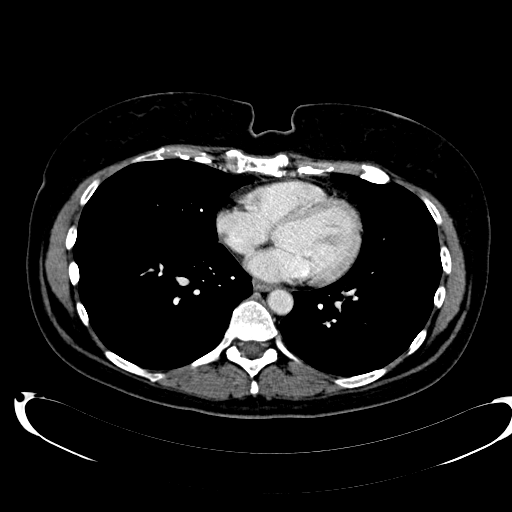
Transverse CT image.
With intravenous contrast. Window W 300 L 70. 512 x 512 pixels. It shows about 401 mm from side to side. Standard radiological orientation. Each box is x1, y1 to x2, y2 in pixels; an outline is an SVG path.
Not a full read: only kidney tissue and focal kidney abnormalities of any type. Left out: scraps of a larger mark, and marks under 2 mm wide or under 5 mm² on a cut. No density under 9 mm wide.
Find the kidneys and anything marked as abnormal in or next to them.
The slice lies above the level of the kidneys, by roughly 10 cm; no kidney tissue is cut.